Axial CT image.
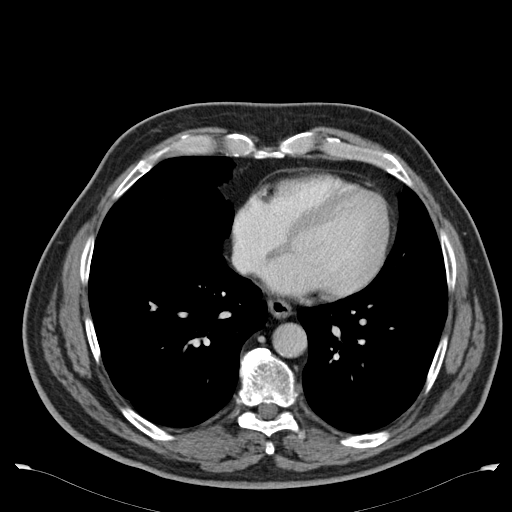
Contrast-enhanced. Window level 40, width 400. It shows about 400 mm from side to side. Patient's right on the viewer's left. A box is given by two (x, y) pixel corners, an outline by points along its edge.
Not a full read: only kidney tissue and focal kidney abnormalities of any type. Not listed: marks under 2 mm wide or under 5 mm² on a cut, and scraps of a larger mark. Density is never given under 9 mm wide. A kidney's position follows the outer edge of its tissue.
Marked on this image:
This slice is roughly 9 cm above the level of the kidneys and shows no kidney.